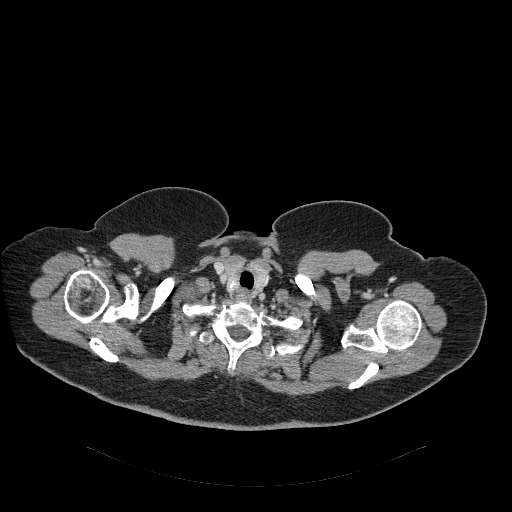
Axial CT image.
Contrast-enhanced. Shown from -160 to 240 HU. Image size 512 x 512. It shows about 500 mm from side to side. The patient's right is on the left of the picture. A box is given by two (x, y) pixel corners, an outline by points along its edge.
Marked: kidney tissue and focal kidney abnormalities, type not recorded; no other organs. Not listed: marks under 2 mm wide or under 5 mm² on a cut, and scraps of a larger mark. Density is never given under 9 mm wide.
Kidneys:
No kidney is on this slice, which lies roughly 25 cm above the level of the kidneys.